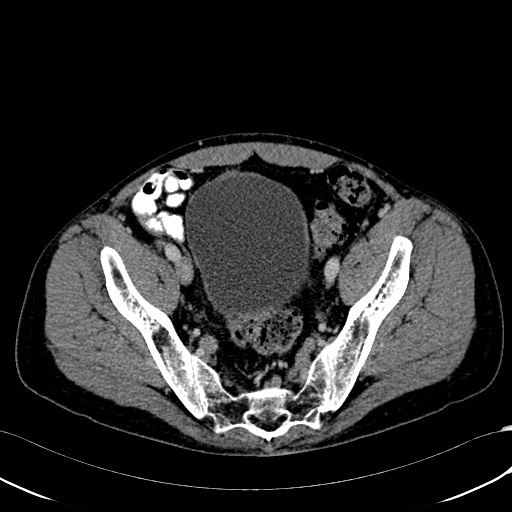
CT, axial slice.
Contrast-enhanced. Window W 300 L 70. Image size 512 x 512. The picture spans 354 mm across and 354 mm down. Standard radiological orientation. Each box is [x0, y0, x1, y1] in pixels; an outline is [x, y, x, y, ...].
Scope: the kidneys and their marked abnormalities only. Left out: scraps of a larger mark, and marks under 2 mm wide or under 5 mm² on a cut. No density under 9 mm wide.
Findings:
This slice is roughly 11 cm below the level of the kidneys and shows no kidney.